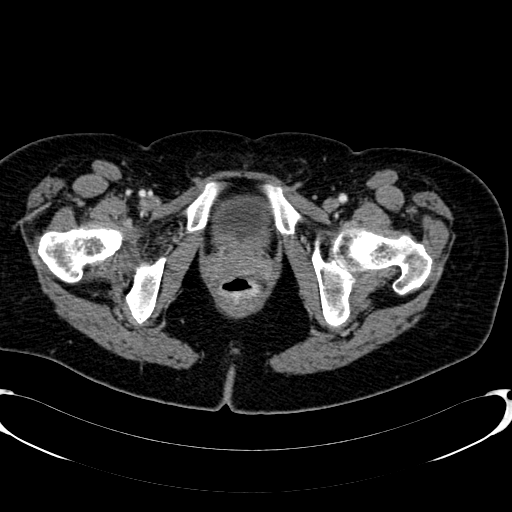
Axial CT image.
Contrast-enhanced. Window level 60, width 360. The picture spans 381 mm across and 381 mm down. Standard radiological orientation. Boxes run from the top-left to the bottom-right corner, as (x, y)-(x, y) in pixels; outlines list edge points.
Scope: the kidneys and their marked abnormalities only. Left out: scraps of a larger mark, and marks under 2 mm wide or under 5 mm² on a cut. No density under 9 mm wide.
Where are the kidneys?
No kidney is on this slice, which lies roughly 18 cm below the level of the kidneys.
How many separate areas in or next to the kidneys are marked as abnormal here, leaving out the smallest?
None.